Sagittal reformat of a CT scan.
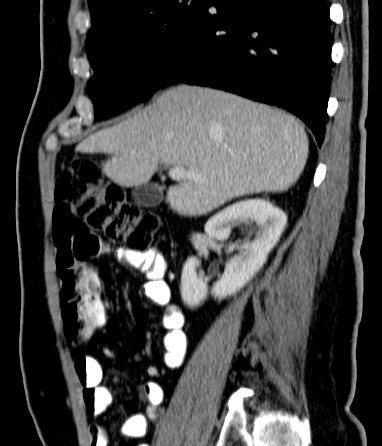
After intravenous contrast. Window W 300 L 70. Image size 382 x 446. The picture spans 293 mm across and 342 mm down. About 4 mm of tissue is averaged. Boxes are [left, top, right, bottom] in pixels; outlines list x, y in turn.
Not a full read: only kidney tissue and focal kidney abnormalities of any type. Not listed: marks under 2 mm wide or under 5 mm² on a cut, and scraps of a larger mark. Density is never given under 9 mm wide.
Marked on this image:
Right kidney tissue: in two parts, outline [191, 256, 195, 256, 199, 259, 200, 264, 197, 270, 199, 273, 204, 277, 208, 278, 209, 280, 208, 284, 209, 292, 207, 296, 199, 306, 193, 309, 188, 308, 184, 303, 181, 294, 181, 279, 183, 267, 187, 259] and outline [253, 198, 267, 199, 286, 215, 287, 222, 282, 232, 282, 236, 279, 239, 277, 245, 268, 256, 263, 267, 241, 289, 230, 296, 220, 298, 212, 292, 215, 282, 222, 276, 227, 262, 231, 257, 238, 252, 239, 247, 254, 237, 256, 227, 254, 224, 240, 225, 235, 227, 231, 231, 230, 236, 226, 240, 211, 240, 207, 236, 205, 225, 213, 215, 215, 215, 218, 211, 221, 211, 225, 207, 228, 207, 240, 200].
No focal abnormality is recorded in the right kidney on this cut.